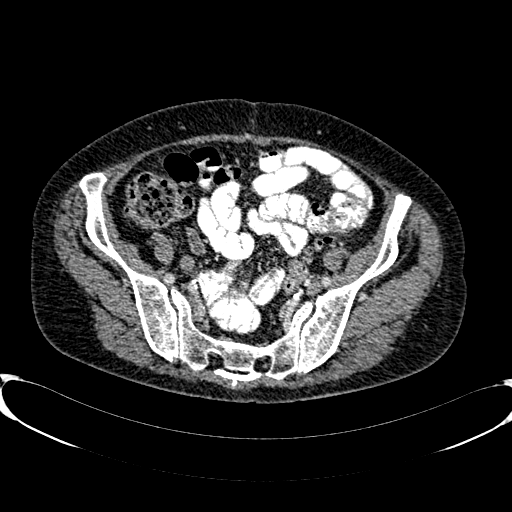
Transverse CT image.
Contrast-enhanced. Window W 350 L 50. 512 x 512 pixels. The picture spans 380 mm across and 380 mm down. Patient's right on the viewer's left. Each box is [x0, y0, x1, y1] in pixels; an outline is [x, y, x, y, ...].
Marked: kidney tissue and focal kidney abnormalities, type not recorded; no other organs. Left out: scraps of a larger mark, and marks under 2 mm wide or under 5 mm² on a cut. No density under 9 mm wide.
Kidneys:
This slice is about 5 cm below the level of the kidney and shows no kidney.